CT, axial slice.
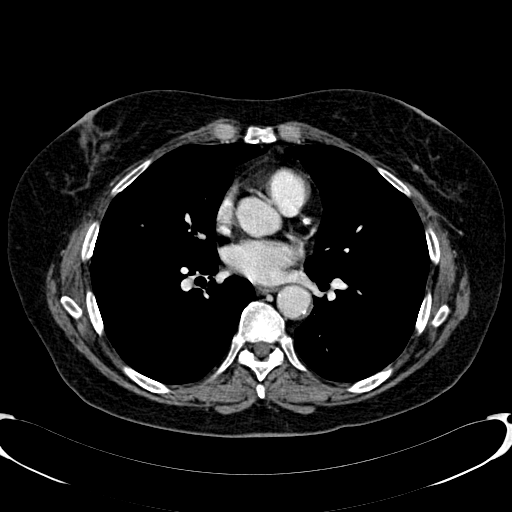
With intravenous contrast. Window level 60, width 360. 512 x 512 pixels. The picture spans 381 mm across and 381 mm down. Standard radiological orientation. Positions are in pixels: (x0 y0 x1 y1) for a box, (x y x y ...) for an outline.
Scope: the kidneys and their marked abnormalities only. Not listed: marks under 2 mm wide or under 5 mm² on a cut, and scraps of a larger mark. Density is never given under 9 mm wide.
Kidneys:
The slice lies above the level of the kidney, by about 11 cm; no kidney tissue is cut.